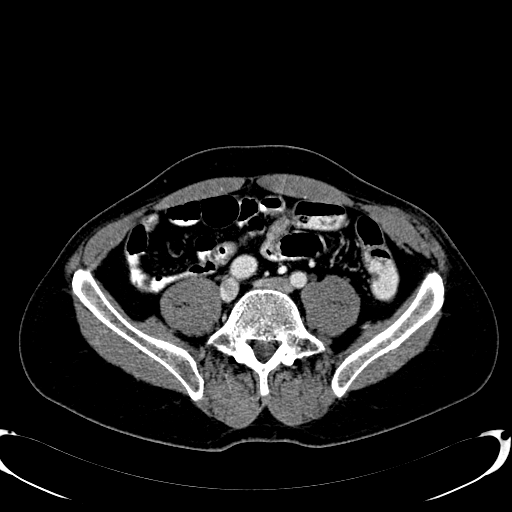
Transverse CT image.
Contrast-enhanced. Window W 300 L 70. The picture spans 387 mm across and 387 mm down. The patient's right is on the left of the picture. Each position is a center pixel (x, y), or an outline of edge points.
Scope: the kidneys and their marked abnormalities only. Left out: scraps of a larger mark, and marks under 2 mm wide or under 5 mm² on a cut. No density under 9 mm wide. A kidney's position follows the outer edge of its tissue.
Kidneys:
The slice lies below the level of the kidney, by about 9 cm; no kidney tissue is cut.